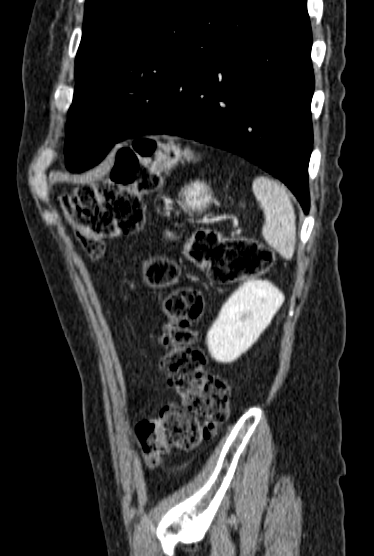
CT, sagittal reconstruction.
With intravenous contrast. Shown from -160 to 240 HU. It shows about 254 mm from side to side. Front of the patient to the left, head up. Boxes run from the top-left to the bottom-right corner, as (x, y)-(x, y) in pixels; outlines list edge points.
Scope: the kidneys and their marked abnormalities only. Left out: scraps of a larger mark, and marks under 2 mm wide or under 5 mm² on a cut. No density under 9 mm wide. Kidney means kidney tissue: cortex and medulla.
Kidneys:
Left kidney tissue: (207, 278)-(286, 364).
No lesion is recorded in the left kidney on this cut.